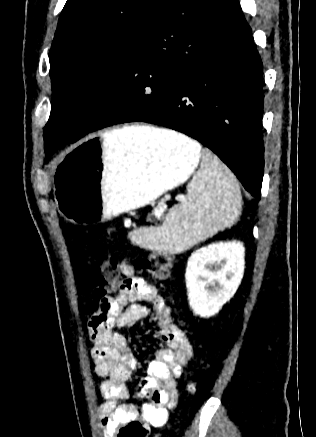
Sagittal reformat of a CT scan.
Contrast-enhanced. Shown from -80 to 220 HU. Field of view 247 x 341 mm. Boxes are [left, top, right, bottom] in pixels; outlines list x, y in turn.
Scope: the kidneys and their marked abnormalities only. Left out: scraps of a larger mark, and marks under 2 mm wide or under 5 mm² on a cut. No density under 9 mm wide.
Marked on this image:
The left renal parenchyma is at [182, 239, 248, 319].
No focal abnormality is marked in the left kidney on this image.